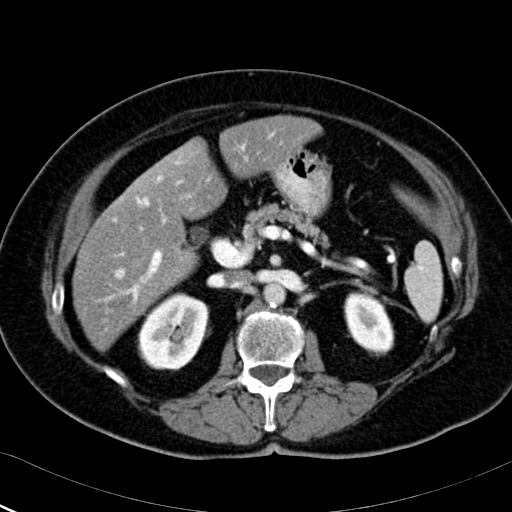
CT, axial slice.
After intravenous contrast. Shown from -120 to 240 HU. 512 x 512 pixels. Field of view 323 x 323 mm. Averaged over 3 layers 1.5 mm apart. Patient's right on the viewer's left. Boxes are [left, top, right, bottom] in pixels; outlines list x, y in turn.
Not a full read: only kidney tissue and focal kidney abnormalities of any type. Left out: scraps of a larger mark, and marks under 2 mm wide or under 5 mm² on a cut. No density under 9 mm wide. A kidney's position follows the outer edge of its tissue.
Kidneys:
Right kidney tissue: outline [180, 295, 199, 301, 206, 306, 208, 314, 204, 338, 193, 357, 180, 368, 156, 368, 145, 359, 140, 341, 141, 331, 150, 316, 164, 302, 174, 296], cut through its upper pole. Left kidney tissue: outline [356, 294, 368, 297, 382, 306, 393, 334, 390, 349, 372, 350, 358, 343, 355, 339, 348, 323, 347, 302, 351, 296], at the level of its upper pole.
No focal lesion is recorded in either kidney on this cut.